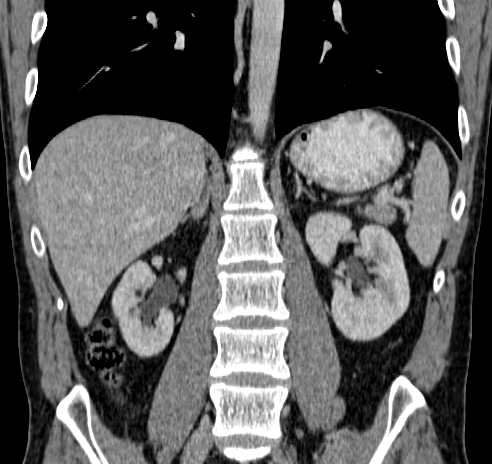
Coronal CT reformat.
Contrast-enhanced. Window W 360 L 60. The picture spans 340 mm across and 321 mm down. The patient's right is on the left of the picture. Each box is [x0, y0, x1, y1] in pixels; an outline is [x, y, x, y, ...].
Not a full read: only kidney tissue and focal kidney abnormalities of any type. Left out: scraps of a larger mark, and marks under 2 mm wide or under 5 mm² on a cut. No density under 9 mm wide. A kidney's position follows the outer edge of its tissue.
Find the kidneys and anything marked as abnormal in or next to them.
Right kidney [111, 260, 176, 360]. Left kidney tissue: in two parts, outline [324, 212, 331, 212, 341, 217, 345, 217, 351, 222, 349, 230, 346, 230, 343, 233, 335, 249, 333, 258, 325, 265, 321, 260, 315, 256, 310, 247, 307, 239, 306, 229, 307, 223, 313, 217, 316, 217] and outline [365, 226, 381, 226, 383, 228, 386, 228, 386, 230, 392, 234, 401, 251, 404, 265, 406, 267, 405, 272, 407, 281, 410, 286, 410, 303, 404, 313, 377, 338, 371, 339, 369, 341, 356, 341, 350, 338, 339, 328, 335, 321, 335, 316, 332, 308, 332, 300, 334, 298, 336, 286, 339, 288, 345, 286, 359, 297, 360, 297, 367, 291, 370, 286, 372, 286, 377, 281, 379, 270, 374, 261, 367, 260, 365, 249, 361, 245, 360, 241, 360, 233, 362, 228].
Lesion of the right kidney, 7 mm, at [128, 307, 138, 318].
No focal abnormality is marked in the left kidney on this image.